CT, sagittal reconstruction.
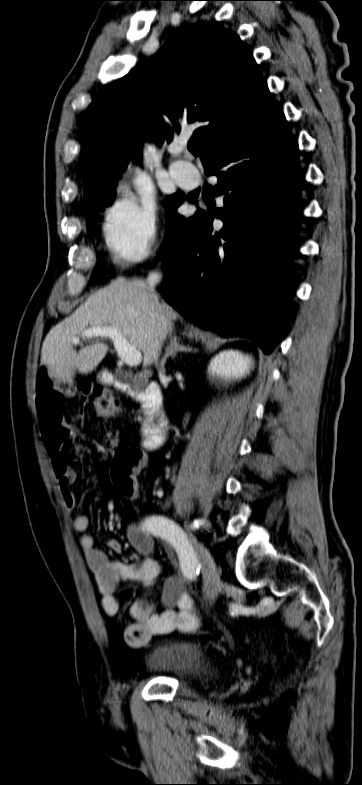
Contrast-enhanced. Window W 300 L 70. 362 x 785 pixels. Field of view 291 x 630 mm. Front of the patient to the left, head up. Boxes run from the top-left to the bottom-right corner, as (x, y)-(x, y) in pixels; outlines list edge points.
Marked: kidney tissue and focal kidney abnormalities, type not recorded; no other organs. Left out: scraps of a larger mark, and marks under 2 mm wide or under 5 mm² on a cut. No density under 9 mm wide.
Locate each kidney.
Right kidney tissue: outline (234, 349) (250, 356) (253, 359) (253, 366) (251, 368) (251, 371) (245, 376) (233, 380) (225, 380) (223, 378) (213, 378) (210, 376) (208, 373) (210, 362) (221, 352).
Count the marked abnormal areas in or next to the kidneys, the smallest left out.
None.
No focal abnormality is marked in the right kidney on this image.